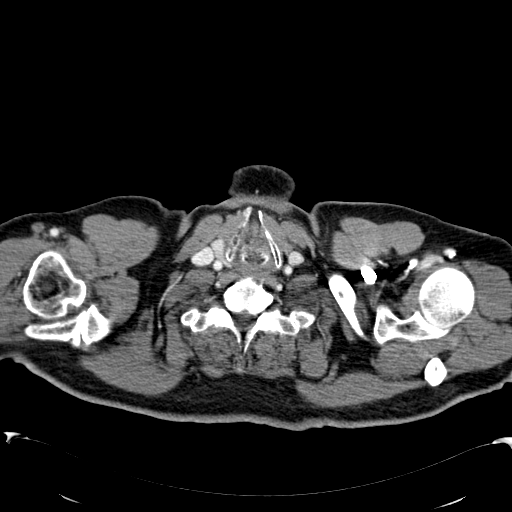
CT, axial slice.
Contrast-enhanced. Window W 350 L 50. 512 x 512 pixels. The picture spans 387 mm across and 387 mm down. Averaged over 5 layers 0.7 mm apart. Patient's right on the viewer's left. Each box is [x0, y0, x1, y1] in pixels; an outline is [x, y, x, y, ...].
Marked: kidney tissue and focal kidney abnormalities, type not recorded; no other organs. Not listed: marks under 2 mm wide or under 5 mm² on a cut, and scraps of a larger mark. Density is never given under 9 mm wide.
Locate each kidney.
No kidney is on this slice, which lies roughly 27 cm above the level of the kidneys.
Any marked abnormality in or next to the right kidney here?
No.
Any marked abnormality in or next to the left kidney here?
No.